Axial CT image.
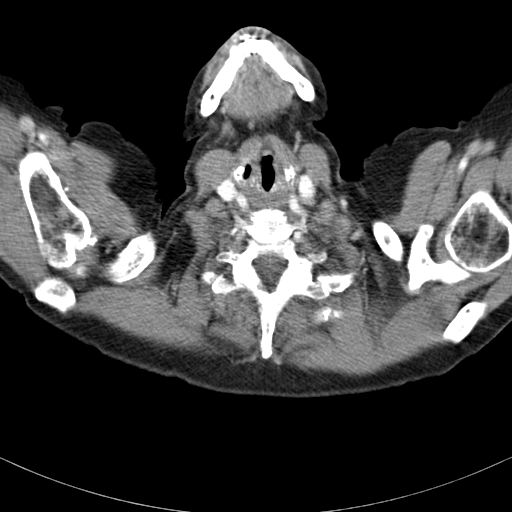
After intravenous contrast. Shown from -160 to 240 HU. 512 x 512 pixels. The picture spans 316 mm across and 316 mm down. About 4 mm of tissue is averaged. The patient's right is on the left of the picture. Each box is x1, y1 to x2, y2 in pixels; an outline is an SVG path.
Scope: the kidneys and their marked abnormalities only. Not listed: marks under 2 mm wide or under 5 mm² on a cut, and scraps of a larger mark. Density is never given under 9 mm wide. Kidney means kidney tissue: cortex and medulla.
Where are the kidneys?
This slice is roughly 20 cm above the level of the kidneys and shows no kidney.
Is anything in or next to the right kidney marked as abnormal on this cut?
No.
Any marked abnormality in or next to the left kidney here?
No.